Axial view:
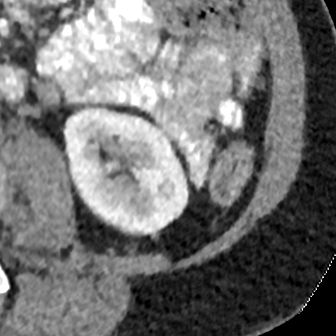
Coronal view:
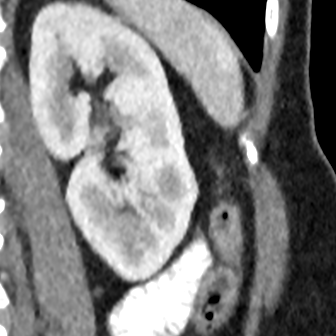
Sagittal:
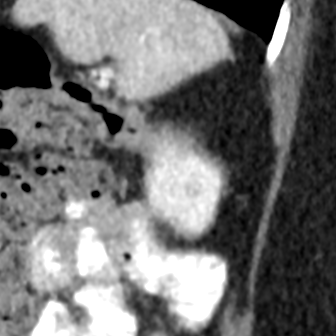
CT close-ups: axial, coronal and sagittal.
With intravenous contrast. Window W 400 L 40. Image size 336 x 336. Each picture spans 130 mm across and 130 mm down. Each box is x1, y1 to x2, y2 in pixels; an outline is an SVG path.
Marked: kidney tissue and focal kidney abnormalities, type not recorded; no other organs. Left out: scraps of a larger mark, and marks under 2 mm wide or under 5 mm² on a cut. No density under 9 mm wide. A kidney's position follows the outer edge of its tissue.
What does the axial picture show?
Left kidney x1=62 y1=106 x2=192 y2=238, cut through its lower third.
No focal abnormality is recorded in the left kidney on this cut.
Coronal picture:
Left kidney tissue: x1=26 y1=0 x2=201 y2=283.
The left kidney shows no marked focal abnormality here.
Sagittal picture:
Left kidney x1=141 y1=123 x2=231 y2=240.
The left kidney shows no marked focal abnormality here.